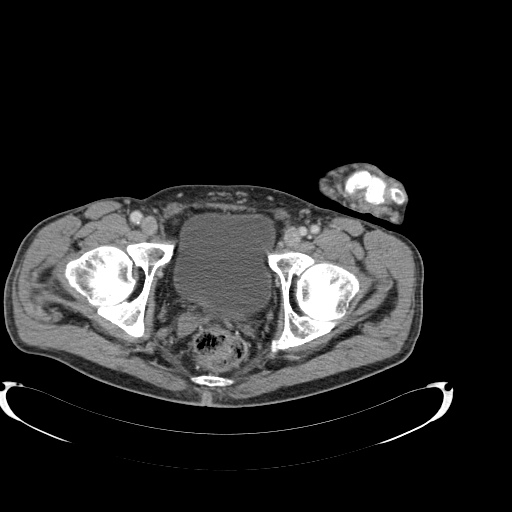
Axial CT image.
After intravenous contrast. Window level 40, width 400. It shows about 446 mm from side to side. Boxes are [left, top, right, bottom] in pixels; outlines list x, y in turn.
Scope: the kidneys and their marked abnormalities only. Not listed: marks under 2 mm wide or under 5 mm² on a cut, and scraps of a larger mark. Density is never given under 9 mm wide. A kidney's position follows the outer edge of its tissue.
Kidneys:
No kidney is on this slice, which lies about 16 cm below the level of the kidneys.